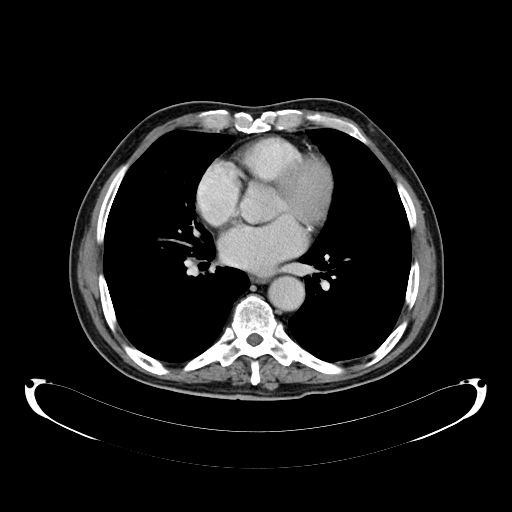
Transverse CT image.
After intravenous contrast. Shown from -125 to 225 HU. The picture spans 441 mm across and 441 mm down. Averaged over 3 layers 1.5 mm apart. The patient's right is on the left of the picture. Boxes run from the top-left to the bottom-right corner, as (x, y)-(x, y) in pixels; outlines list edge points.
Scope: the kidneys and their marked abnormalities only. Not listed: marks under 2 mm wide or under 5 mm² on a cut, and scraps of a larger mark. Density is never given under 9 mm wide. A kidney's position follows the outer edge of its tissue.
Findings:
The slice lies above the level of the kidneys, by about 10 cm; no kidney tissue is cut.